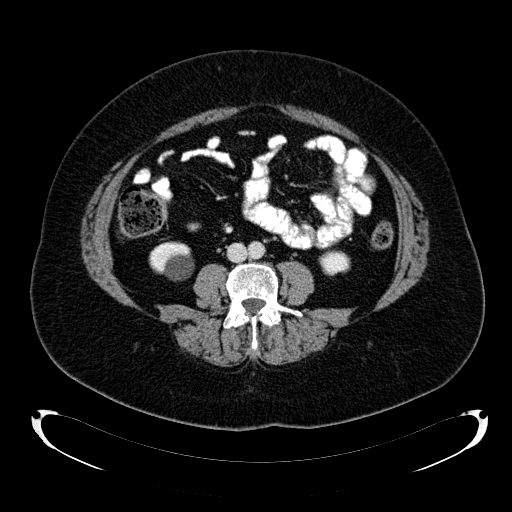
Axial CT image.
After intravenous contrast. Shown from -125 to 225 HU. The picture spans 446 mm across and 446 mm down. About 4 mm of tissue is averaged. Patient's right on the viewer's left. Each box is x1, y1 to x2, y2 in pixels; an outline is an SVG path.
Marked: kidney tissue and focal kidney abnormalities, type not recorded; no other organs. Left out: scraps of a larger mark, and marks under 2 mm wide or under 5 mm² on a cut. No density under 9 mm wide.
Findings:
Right kidney tissue: outline M167 243L182 244L187 248L189 251V255L179 254L177 256L167 260L165 263L164 270L160 271L155 268L151 263V255L156 248Z, cut through its lower pole. Left kidney x1=317 y1=249 x2=352 y2=278, cut through its lower pole.
Abnormality of the right kidney, posteromedial part, 30 x 23 mm, outline M178 254L190 255L195 260L194 263L195 269L192 276L185 281L181 282L169 280L163 274L166 260L176 256Z; mean about 5 HU, close to water in density.
The left kidney shows no marked abnormality here.